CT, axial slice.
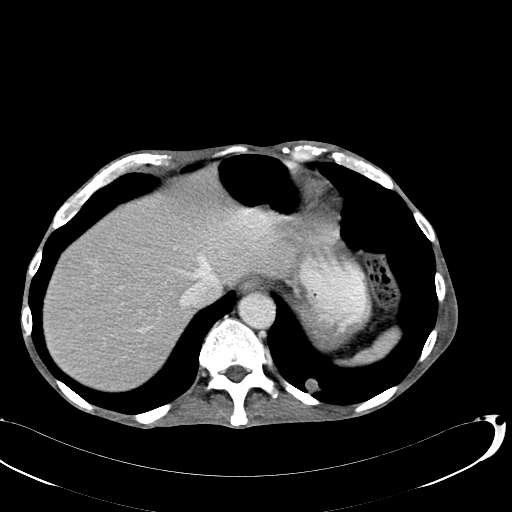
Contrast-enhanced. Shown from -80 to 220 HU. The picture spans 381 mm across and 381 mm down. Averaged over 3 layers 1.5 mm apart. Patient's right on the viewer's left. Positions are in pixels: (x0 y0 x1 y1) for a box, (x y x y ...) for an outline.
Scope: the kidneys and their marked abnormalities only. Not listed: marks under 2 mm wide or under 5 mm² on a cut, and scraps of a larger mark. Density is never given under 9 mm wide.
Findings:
The slice lies above the level of the kidney, by roughly 9 cm; no kidney tissue is cut.